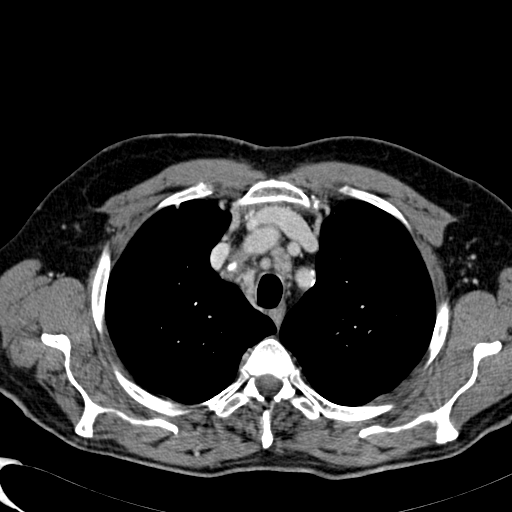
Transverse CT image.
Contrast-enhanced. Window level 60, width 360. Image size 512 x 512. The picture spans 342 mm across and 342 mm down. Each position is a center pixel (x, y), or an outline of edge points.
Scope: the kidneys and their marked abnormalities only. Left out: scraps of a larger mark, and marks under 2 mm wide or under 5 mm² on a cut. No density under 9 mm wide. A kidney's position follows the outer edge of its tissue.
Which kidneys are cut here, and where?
The slice lies above the level of the kidneys, by roughly 22 cm; no kidney tissue is cut.
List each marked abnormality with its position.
None.